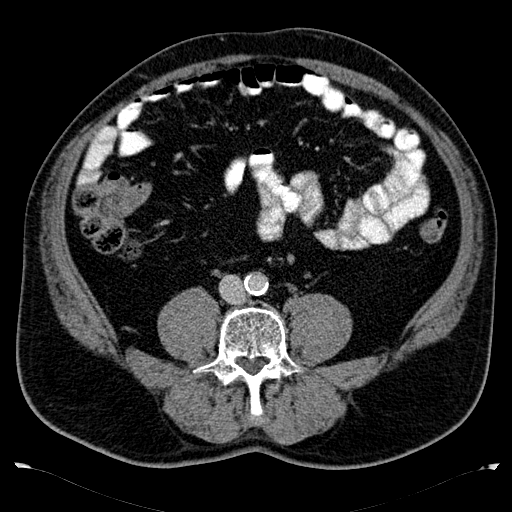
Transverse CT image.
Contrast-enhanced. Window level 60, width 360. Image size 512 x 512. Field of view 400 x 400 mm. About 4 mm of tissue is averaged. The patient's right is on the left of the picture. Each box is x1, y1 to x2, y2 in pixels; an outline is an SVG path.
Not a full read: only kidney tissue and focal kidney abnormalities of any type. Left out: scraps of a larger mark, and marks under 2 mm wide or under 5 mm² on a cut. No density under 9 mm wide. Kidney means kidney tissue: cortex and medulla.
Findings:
No kidney is on this slice, which lies less than 3 cm below the level of the kidneys.